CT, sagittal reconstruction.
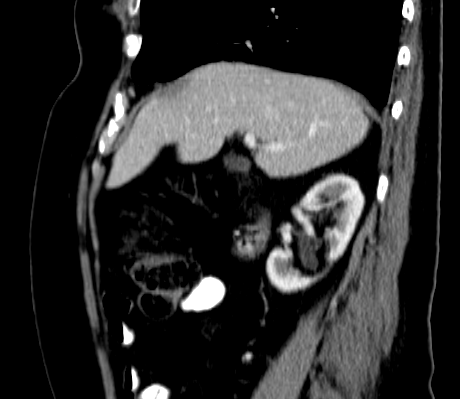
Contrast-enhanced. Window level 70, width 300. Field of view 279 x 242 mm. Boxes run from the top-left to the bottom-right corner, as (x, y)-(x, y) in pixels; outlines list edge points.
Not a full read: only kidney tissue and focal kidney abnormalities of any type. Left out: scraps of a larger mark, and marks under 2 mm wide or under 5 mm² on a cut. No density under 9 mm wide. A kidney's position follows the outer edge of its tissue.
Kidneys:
Right kidney tissue: in two parts, outline (277, 248) (281, 249) (286, 255) (286, 259) (289, 267) (296, 272) (300, 277) (312, 278) (316, 276) (317, 279) (312, 280) (306, 287) (293, 291) (284, 291) (277, 288) (271, 282) (267, 271) (267, 259) (271, 253) and outline (336, 174) (347, 175) (352, 178) (359, 185) (365, 197) (364, 206) (359, 215) (360, 217) (356, 222) (349, 243) (343, 255) (331, 263) (331, 239) (333, 237) (337, 223) (337, 218) (332, 204) (336, 202) (327, 196) (318, 197) (312, 202) (305, 202) (305, 199) (307, 191) (310, 190) (325, 176).
No focal abnormality is marked in the right kidney on this image.